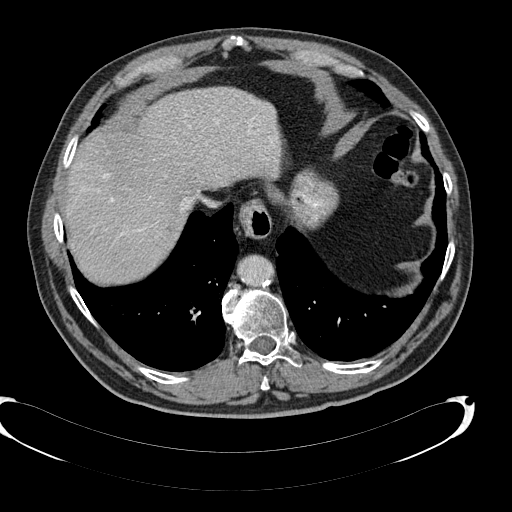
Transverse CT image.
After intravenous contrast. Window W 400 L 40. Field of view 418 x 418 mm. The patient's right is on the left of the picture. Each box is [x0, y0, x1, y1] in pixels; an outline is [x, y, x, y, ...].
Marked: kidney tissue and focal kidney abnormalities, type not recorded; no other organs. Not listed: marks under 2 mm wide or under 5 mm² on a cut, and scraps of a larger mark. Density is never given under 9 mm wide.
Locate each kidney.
The slice lies above the level of the kidneys, by roughly 6 cm; no kidney tissue is cut.
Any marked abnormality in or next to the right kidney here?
No.
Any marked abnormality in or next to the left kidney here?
No.